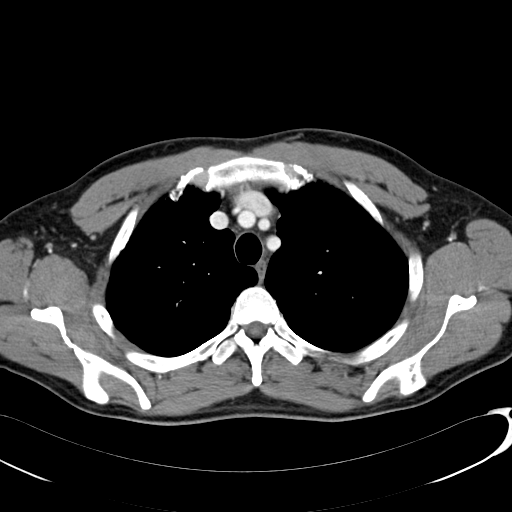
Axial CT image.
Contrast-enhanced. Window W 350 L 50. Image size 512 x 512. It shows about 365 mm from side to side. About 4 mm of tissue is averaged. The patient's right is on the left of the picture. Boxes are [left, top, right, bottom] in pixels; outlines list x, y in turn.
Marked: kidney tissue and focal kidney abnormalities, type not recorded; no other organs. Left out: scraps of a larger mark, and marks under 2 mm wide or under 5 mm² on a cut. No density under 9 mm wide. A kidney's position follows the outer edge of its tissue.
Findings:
No kidney is on this slice, which lies roughly 23 cm above the level of the kidneys.